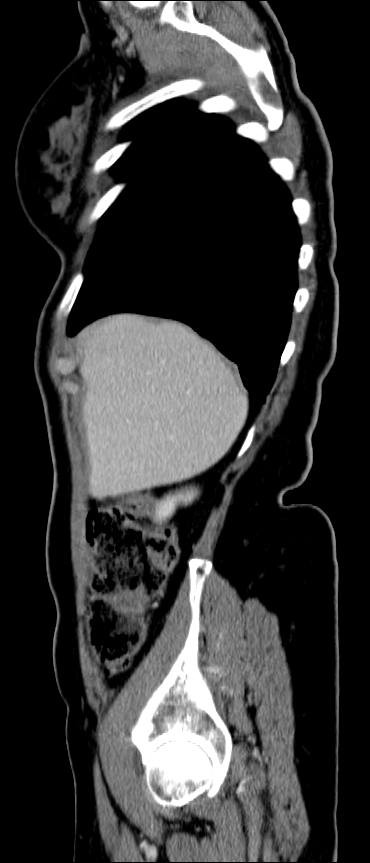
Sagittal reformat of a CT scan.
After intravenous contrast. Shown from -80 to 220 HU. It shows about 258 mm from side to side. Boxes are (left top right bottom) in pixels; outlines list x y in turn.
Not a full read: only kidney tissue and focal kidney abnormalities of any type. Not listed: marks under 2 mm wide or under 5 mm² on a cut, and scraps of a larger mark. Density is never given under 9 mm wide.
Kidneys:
Right kidney tissue: outline (185 490 195 491 195 497 190 502 180 504 175 510 174 513 169 517 165 517 159 519 155 516 155 509 160 501 169 495 175 495 177 493 183 492).
The right kidney shows no marked focal lesion here.